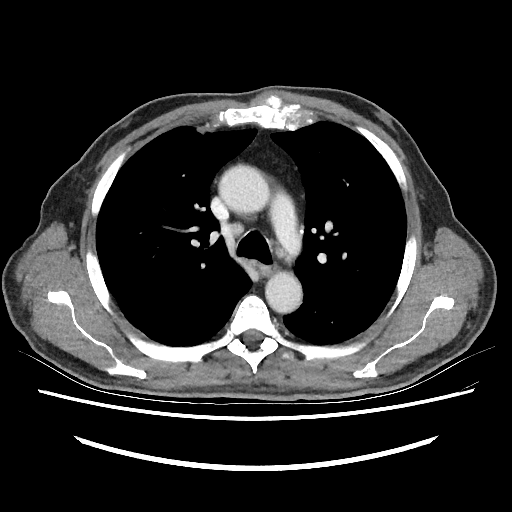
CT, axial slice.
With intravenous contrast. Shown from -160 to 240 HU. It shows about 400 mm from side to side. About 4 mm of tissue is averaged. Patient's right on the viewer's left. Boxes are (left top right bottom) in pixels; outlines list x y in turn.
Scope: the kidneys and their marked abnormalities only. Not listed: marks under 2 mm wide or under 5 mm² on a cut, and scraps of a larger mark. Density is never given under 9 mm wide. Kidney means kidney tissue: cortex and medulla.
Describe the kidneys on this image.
No kidney is on this slice, which lies about 15 cm above the level of the kidneys.